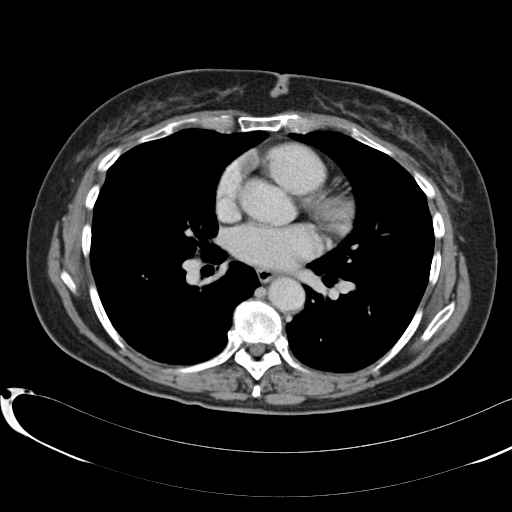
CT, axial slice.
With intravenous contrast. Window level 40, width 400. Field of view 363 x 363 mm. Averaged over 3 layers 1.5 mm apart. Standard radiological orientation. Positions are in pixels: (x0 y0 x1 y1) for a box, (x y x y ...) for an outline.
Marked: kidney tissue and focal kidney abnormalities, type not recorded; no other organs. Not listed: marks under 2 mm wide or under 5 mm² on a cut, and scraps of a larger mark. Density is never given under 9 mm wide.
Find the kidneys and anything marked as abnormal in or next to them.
This slice is about 12 cm above the level of the kidneys and shows no kidney.